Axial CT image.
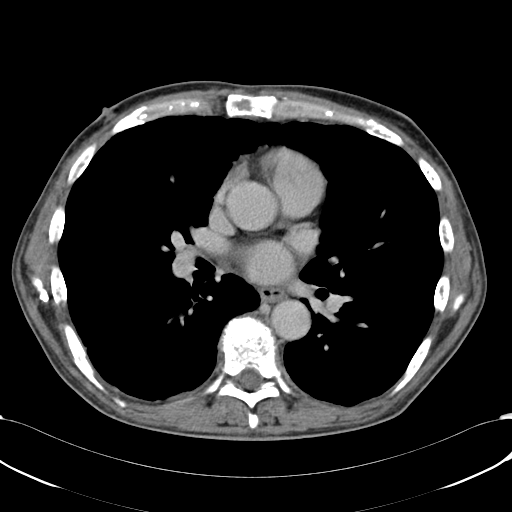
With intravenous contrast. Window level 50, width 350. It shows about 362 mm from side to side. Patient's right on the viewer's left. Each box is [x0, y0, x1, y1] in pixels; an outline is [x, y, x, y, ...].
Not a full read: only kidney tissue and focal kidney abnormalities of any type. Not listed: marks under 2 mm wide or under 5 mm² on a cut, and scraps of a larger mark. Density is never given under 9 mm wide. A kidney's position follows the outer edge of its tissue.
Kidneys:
The slice lies above the level of the kidneys, by about 13 cm; no kidney tissue is cut.